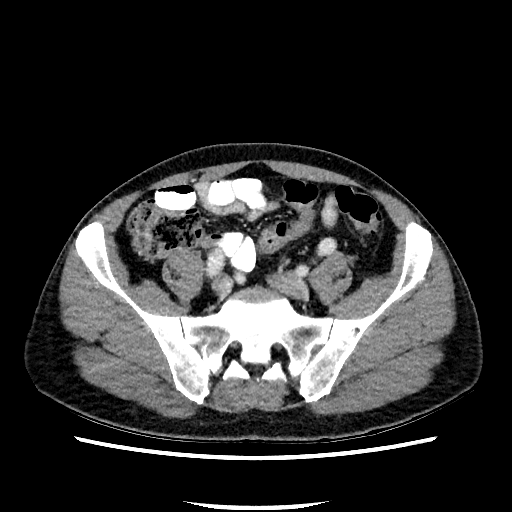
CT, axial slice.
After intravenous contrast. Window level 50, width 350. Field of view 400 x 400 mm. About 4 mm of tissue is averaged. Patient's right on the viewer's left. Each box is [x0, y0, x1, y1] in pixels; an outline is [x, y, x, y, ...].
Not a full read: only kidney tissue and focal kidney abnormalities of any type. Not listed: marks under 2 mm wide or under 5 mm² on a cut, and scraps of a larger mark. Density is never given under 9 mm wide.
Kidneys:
This slice is roughly 10 cm below the level of the kidneys and shows no kidney.